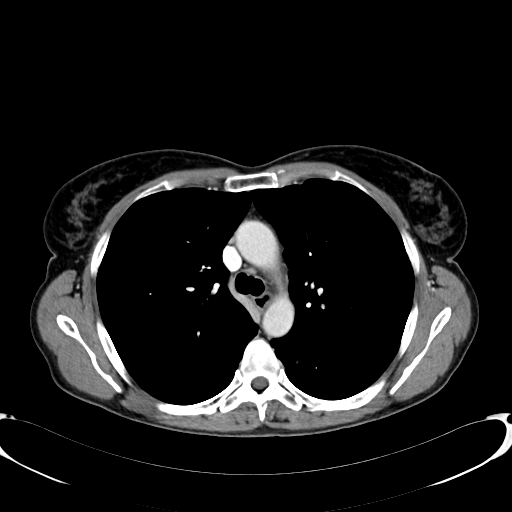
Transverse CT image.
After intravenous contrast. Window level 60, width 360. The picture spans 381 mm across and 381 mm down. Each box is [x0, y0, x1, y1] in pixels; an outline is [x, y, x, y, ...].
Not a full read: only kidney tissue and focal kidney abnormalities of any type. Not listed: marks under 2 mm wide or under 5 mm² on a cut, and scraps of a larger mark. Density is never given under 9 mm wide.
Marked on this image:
This slice is roughly 18 cm above the level of the kidneys and shows no kidney.